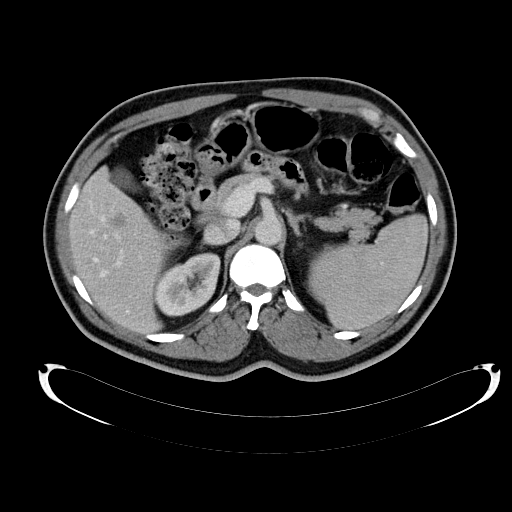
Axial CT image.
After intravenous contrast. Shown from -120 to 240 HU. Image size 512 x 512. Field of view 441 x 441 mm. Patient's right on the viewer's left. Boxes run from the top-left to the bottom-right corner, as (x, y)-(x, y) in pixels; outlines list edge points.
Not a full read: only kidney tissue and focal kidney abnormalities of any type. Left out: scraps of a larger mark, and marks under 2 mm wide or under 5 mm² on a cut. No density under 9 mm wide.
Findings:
Right kidney tissue: outline (203, 254) (215, 255) (220, 260) (219, 276) (217, 277) (216, 286) (211, 298) (201, 307) (183, 315) (171, 316) (164, 313) (157, 301) (157, 288) (162, 277) (170, 269) (178, 264) (185, 263) (195, 256). The left kidney ends at about this level.
No focal abnormality is marked in the right kidney on this image.